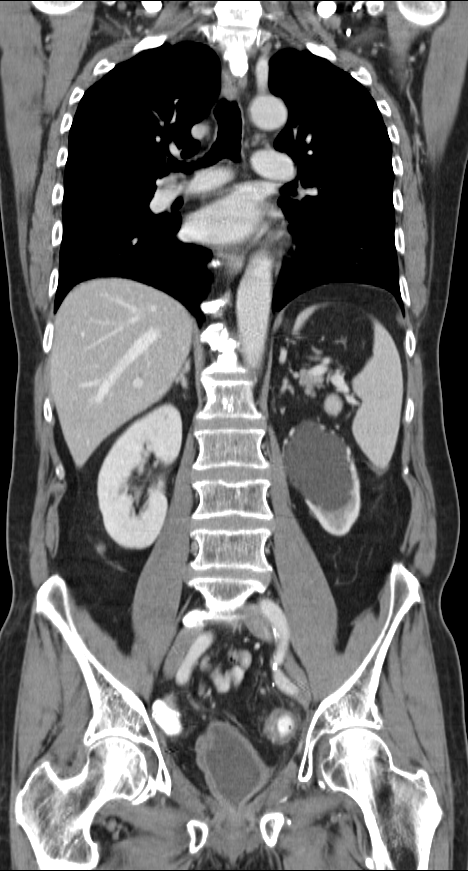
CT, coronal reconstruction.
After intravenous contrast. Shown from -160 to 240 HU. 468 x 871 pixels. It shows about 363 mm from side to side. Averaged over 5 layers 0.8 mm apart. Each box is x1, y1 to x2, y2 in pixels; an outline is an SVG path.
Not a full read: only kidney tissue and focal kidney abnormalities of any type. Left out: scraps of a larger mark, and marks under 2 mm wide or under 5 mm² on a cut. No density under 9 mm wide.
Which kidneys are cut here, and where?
Right kidney tissue: outline M164 405L173 406L178 410L182 418V442L180 450L173 462L170 464H162L158 458L157 452L154 449L152 443L150 441H148L141 452L143 458L142 460L130 474L127 483L126 494L129 499L128 507L130 513L133 516H138L146 506L149 495L153 491L162 487L167 500V512L165 520L153 543L150 546L143 549H130L116 542L108 534L104 526L103 514L100 509L98 500V479L100 471L109 452L116 441L124 432L141 418Z. Left kidney tissue: outline M351 462L354 463L360 486V511L357 520L351 529L344 536H332L328 532H326L322 527L320 522L311 512L306 501L310 499L319 507L327 511H332L335 509H339L341 507H345L351 500Z.
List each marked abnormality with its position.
No focal abnormality is marked in either kidney on this image.